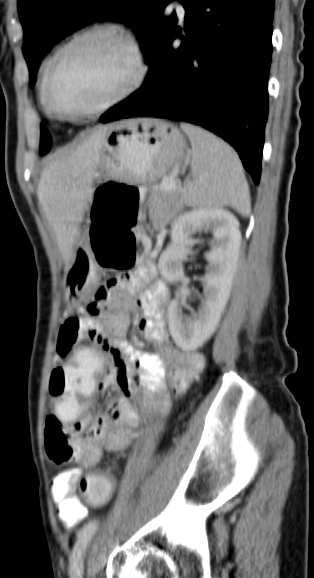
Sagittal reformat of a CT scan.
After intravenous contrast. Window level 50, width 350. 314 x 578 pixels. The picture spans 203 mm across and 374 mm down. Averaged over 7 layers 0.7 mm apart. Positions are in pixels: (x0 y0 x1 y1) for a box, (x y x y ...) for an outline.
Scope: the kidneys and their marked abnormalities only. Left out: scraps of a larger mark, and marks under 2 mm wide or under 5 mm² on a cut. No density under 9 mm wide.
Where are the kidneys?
Left kidney (156 205 244 354).
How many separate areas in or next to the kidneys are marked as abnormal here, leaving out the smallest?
None.
The left kidney shows no marked abnormality here.